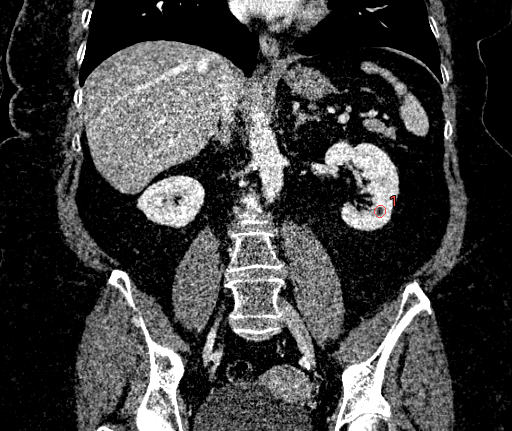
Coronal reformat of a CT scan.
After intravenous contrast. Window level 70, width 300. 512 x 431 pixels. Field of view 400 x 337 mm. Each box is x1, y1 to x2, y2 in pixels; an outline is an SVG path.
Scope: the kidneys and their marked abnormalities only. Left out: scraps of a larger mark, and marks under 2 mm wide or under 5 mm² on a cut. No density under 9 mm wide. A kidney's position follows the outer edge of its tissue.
Right kidney tissue: outline M177 174H187L197 180L204 189V199L199 210L187 225L182 227H172L151 220L141 209L140 202L142 195L151 186L160 182L163 179L175 176Z. Left kidney tissue: outline M342 142L352 147L360 145L362 143H370L383 151L396 168L398 176L397 200L394 204L392 214L389 220L384 226L379 229L357 230L355 228L348 226L342 218L343 206L346 204L352 205L359 210L369 209L372 205V196L369 190L370 182L365 178L362 171L354 164L349 161L339 166L328 165L325 163V155L330 147L336 143Z.
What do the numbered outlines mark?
1. 7 by 6 mm focal abnormality of the left kidney, lateral lower pole.